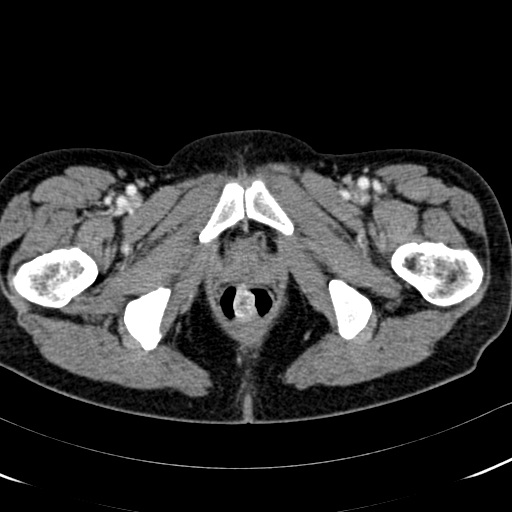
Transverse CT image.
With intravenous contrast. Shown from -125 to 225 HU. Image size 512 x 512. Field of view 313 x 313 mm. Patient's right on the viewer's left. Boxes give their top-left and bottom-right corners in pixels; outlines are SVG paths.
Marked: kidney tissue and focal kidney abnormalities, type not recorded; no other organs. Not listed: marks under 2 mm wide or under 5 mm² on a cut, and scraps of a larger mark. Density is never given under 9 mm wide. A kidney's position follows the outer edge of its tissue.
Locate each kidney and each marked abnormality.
The slice lies below the level of the kidneys, by about 21 cm; no kidney tissue is cut.